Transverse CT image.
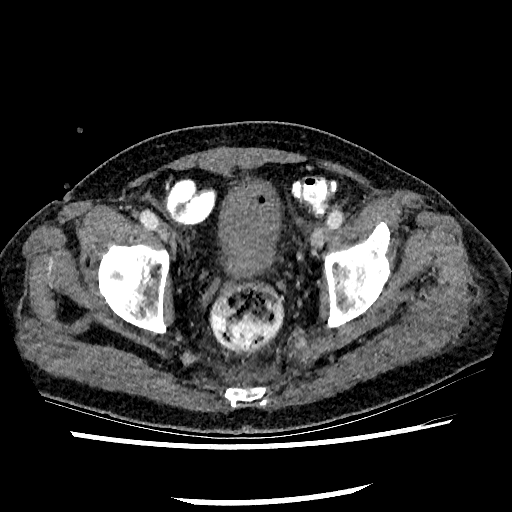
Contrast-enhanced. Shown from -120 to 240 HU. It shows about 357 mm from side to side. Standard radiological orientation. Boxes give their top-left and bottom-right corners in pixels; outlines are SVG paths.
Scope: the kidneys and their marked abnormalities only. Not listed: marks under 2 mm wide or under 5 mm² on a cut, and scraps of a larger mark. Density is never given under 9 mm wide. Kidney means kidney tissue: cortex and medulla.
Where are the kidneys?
This slice is about 9 cm below the level of the kidneys and shows no kidney.
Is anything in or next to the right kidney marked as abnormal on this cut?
No.
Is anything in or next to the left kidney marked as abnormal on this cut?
No.